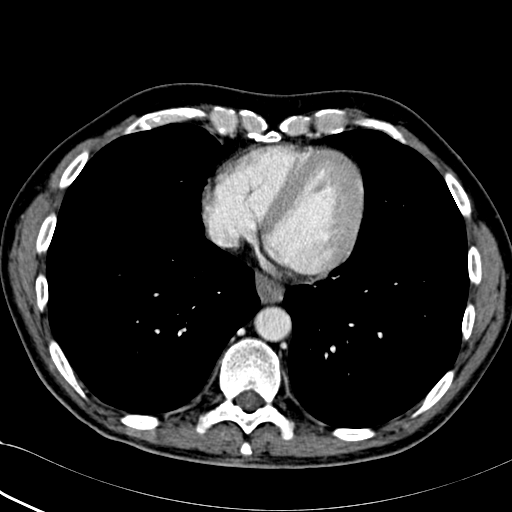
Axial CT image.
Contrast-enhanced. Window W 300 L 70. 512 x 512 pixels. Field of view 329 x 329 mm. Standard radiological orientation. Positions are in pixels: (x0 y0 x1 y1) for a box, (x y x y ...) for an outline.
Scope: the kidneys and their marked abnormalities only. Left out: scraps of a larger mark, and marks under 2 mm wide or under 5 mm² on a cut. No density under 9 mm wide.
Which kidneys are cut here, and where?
The slice lies above the level of the kidney, by roughly 7 cm; no kidney tissue is cut.
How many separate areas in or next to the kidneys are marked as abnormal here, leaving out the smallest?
None.